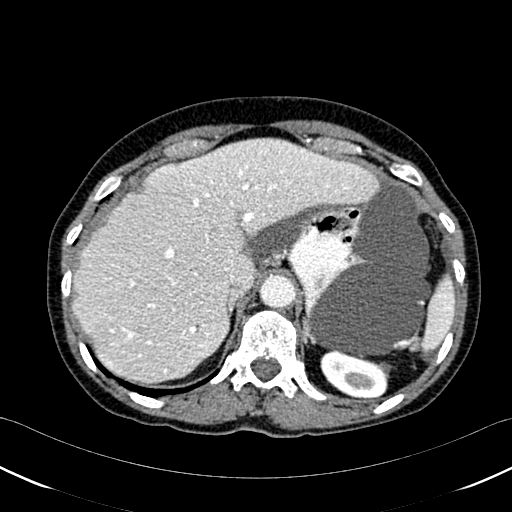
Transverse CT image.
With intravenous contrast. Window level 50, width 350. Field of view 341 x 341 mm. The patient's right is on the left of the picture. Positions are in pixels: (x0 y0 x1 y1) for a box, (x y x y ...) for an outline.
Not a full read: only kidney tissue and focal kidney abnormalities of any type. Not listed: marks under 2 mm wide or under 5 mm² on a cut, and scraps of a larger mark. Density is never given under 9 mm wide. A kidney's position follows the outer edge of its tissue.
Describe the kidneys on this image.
No right kidney on this image. Left kidney tissue: outline (332 353 345 354 346 356 356 357 357 359 366 360 367 362 371 362 375 365 380 366 387 377 386 390 377 398 356 398 352 397 352 395 348 395 347 393 344 393 341 390 339 390 334 384 330 383 329 379 324 374 323 366 321 365 323 362 323 357 326 354); the slice crosses its upper pole.
No focal abnormality is marked in the left kidney on this image.